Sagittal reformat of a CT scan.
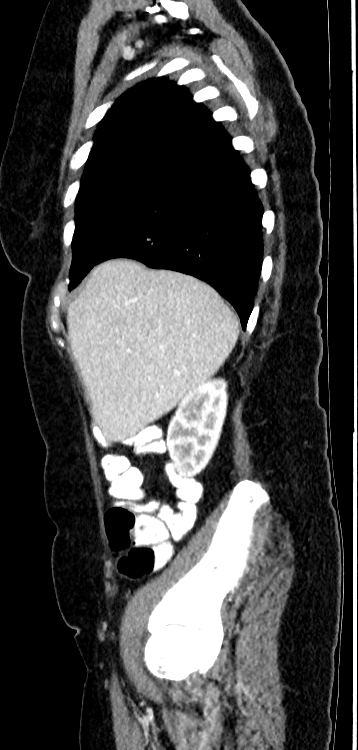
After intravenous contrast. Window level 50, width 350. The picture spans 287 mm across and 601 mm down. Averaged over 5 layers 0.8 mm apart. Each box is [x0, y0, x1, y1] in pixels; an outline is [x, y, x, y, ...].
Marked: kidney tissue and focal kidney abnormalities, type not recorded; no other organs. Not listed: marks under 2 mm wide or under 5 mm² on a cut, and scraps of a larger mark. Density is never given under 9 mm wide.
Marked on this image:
Right kidney tissue: outline [213, 379, 223, 379, 226, 382, 228, 402, 226, 407, 225, 422, 222, 426, 218, 443, 213, 455, 206, 467, 195, 476, 184, 478, 178, 475, 178, 471, 167, 451, 167, 430, 173, 415, 182, 402, 195, 390].
No lesion is recorded in the right kidney on this cut.